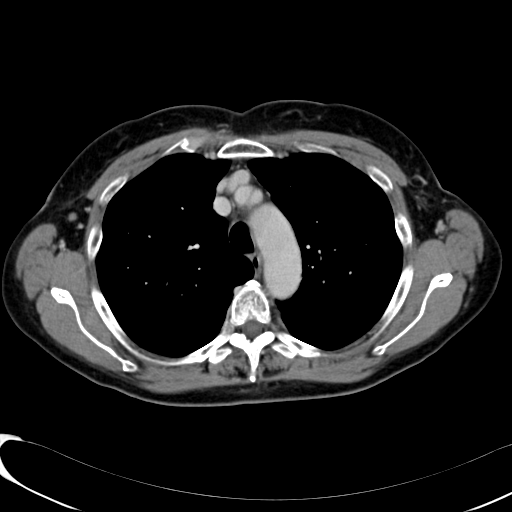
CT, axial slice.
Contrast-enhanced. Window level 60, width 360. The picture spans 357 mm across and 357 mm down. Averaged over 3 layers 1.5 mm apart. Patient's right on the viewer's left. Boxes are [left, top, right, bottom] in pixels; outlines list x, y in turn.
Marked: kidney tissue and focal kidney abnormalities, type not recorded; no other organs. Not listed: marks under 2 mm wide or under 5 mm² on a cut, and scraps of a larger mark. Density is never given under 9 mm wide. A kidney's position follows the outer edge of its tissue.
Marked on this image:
No kidney is on this slice, which lies roughly 20 cm above the level of the kidneys.